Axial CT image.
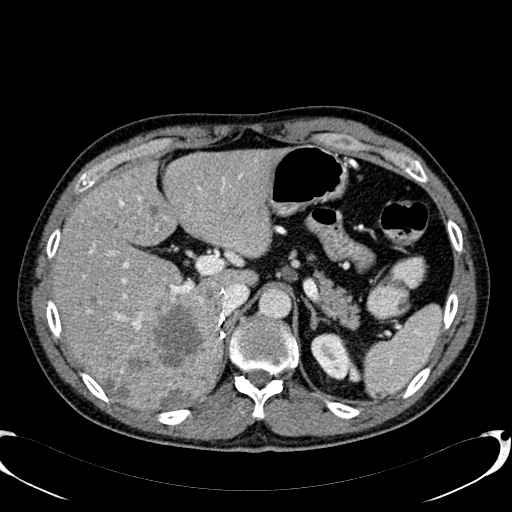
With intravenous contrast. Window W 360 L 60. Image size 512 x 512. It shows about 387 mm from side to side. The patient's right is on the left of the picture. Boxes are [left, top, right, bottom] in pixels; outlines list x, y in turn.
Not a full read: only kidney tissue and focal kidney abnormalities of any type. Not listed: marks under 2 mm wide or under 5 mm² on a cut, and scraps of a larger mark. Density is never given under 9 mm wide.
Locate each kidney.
The right kidney is not seen on this cut. The left renal parenchyma is at [309, 333, 363, 383], cut through its upper third.
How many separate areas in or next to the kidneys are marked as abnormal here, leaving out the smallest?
None.
The left kidney shows no marked focal lesion here.